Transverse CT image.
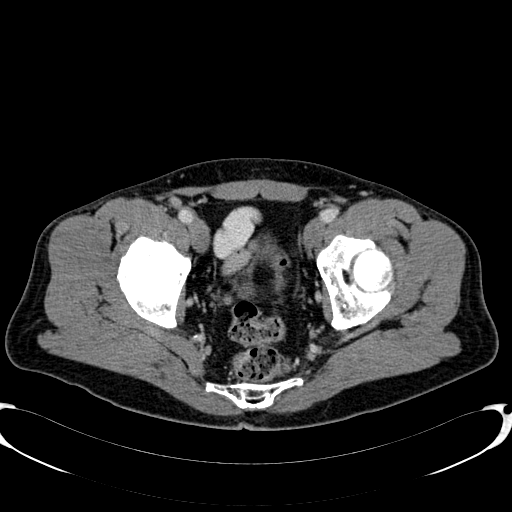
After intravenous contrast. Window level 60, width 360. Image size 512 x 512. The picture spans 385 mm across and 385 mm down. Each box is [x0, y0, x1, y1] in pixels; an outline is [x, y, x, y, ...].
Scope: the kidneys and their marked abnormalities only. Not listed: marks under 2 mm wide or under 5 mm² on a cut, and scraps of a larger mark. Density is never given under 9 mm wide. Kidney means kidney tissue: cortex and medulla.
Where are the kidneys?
No kidney is on this slice, which lies roughly 14 cm below the level of the kidneys.
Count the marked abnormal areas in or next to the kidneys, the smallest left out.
None.